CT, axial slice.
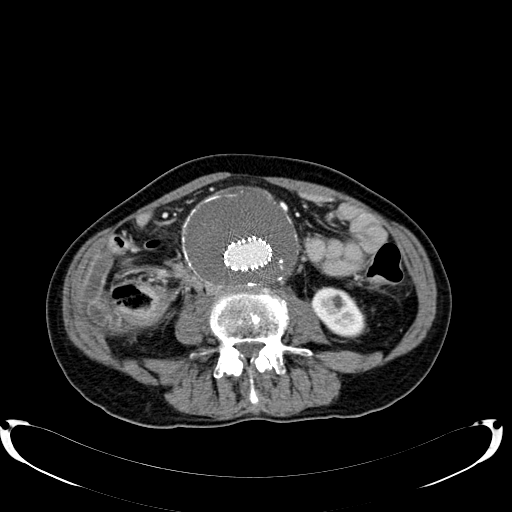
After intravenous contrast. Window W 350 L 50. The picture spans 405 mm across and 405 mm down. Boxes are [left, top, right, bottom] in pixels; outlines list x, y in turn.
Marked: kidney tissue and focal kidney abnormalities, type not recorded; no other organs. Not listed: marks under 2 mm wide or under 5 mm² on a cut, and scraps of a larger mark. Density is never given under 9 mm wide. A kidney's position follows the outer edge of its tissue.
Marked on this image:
The right kidney is not seen on this cut. Left kidney [310, 285, 367, 338]; the slice crosses its lower third.
| Finding | Site and notes | Size | Density | Location |
|---|---|---|---|---|
| abnormality, left kidney | anterior part | 12 mm | - | [332, 294, 345, 311] |